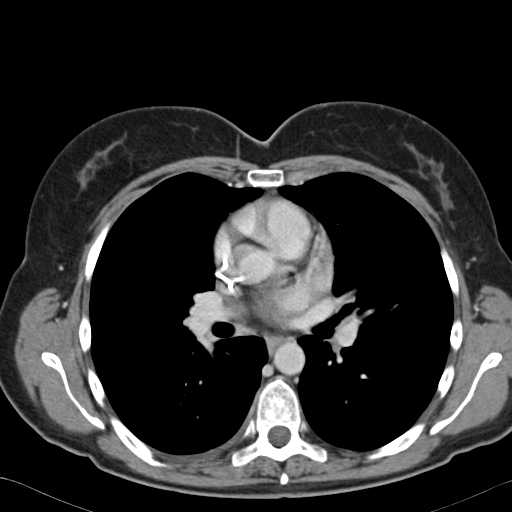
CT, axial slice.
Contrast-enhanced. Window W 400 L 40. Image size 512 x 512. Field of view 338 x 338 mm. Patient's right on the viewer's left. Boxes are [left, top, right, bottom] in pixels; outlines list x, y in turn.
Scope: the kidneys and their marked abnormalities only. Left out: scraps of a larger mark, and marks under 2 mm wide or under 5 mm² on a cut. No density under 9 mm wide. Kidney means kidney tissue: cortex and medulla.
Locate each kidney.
This slice is about 12 cm above the level of the kidneys and shows no kidney.
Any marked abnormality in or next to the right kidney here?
No.
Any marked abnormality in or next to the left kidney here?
No.